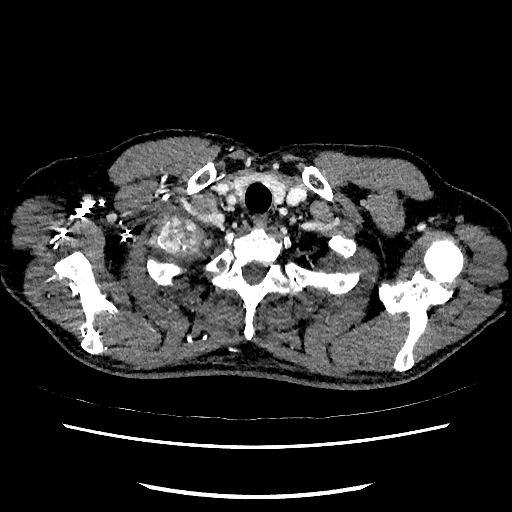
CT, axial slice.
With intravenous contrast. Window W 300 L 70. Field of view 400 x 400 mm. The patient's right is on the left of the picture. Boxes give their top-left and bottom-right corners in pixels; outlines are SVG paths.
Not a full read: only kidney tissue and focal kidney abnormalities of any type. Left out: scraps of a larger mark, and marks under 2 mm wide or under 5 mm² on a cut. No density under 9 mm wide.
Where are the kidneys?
No kidney is on this slice, which lies roughly 24 cm above the level of the kidneys.
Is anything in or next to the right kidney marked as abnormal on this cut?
No.
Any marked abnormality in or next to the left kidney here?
No.